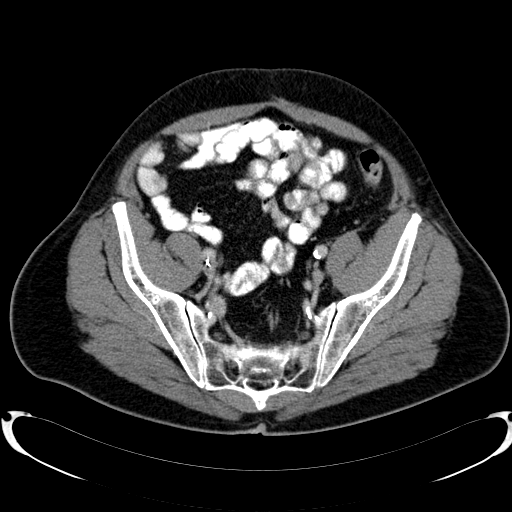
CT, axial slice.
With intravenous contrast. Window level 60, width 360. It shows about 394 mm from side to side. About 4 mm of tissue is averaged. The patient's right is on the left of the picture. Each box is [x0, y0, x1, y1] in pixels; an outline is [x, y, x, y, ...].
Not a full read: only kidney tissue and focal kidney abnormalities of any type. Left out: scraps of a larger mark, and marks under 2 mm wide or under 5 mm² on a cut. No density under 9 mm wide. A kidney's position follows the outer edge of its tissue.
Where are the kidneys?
This slice is about 10 cm below the level of the kidneys and shows no kidney.
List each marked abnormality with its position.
None.